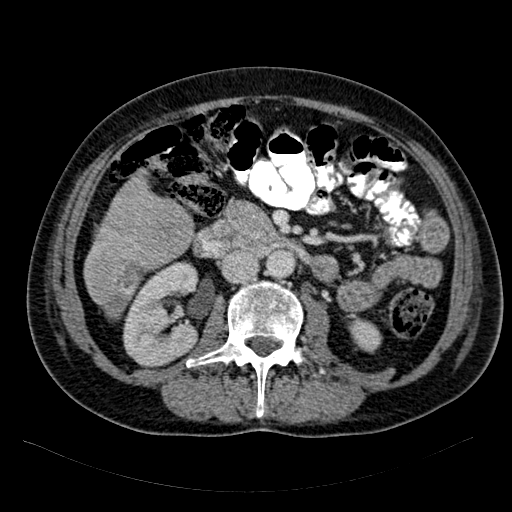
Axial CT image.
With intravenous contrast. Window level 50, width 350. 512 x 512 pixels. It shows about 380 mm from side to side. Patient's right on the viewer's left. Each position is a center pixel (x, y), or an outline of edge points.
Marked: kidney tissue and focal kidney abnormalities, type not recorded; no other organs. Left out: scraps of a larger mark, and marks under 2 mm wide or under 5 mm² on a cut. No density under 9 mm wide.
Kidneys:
Right kidney tissue: outline (178, 264) (188, 265) (191, 268) (194, 267) (195, 272) (198, 276) (198, 282) (195, 289) (191, 292) (174, 293) (164, 298) (163, 306) (168, 318) (162, 324) (166, 327) (161, 328) (160, 338) (161, 339) (170, 336) (174, 329) (177, 328) (174, 326) (192, 325) (191, 327) (194, 328) (193, 330) (196, 333) (197, 341) (192, 348) (186, 351) (180, 357) (163, 366) (151, 367) (141, 365) (135, 361) (125, 350) (124, 325) (127, 315) (133, 306) (135, 300) (138, 298) (138, 295) (148, 283) (158, 274), at the level of its middle third. Left kidney tissue: outline (358, 321) (369, 321) (379, 331) (379, 333) (381, 335) (381, 343) (376, 350) (363, 350) (358, 346) (353, 335) (353, 325); the slice crosses its lower third.
No focal abnormality is recorded in either kidney on this cut.